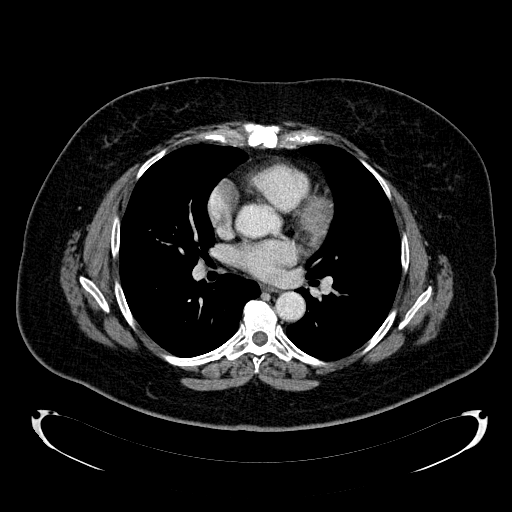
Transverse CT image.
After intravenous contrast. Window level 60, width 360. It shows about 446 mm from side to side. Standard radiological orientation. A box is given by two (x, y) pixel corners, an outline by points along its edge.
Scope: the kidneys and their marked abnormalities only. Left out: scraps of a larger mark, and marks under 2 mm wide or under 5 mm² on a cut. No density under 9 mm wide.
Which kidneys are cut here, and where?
This slice is roughly 14 cm above the level of the kidneys and shows no kidney.
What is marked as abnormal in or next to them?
None.